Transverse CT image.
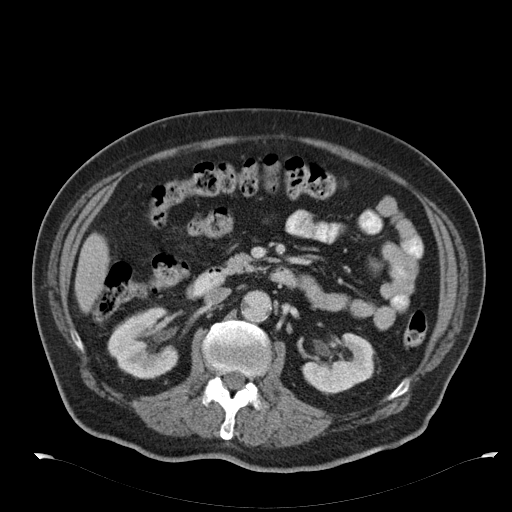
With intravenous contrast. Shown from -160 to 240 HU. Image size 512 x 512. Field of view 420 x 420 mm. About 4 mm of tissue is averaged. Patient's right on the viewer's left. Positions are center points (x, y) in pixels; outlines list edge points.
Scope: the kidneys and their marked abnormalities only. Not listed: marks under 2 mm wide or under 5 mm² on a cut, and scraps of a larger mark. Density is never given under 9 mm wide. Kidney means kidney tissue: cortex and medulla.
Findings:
Right kidney tissue: outline (150, 308) (163, 308) (164, 310) (166, 310) (166, 315) (158, 319) (154, 327) (151, 329) (147, 329) (144, 333) (142, 333) (138, 340) (141, 343) (143, 343) (145, 345) (146, 350) (153, 355) (159, 354) (167, 347) (173, 347) (177, 351) (178, 358) (177, 363) (166, 373) (158, 375) (154, 378) (141, 379) (138, 377) (134, 377) (132, 374) (124, 372) (119, 367) (117, 359) (113, 357) (110, 351) (108, 350) (108, 343) (110, 342) (112, 334) (115, 332) (119, 325) (125, 322) (130, 317) (137, 315) (140, 312) (147, 311); the slice crosses its middle third. Left kidney tissue: outline (345, 333) (351, 333) (360, 336) (361, 338) (367, 340) (371, 344) (373, 349) (373, 373) (371, 378) (365, 380) (360, 384) (353, 386) (349, 390) (341, 391) (340, 393) (334, 394) (324, 393) (323, 391) (318, 390) (307, 382) (304, 373) (302, 372) (302, 367) (307, 362) (315, 362) (318, 363) (320, 366) (331, 368) (335, 362) (350, 361) (352, 357) (352, 353) (348, 347) (344, 346) (343, 342) (341, 341) (341, 336); the slice crosses its middle third.
No focal lesion is recorded in the left kidney on this cut.